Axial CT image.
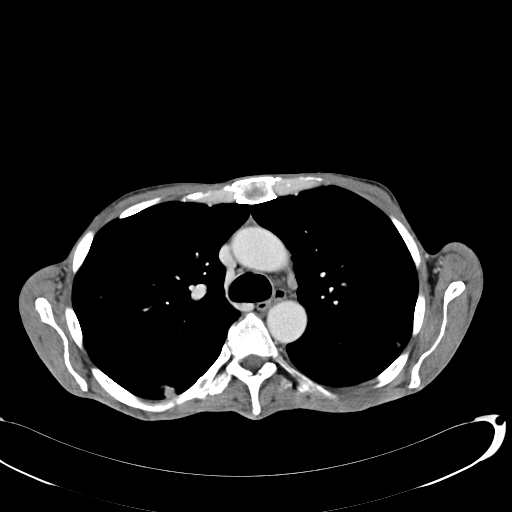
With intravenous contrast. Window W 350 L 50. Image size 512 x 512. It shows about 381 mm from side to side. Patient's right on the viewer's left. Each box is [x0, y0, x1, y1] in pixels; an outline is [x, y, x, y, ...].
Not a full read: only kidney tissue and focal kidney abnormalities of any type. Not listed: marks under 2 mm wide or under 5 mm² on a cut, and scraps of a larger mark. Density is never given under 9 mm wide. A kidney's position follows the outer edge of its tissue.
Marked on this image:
No kidney is on this slice, which lies about 24 cm above the level of the kidney.